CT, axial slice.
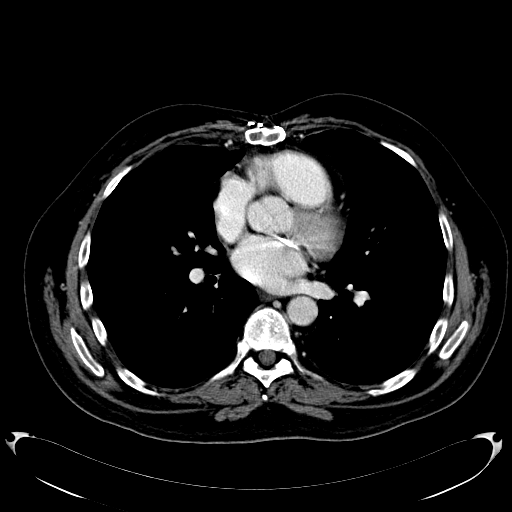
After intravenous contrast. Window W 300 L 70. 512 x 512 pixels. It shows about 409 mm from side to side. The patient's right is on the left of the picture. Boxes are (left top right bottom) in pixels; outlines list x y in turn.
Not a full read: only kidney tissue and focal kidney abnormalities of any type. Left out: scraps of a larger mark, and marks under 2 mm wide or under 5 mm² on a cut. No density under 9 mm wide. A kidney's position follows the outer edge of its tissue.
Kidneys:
No kidney is on this slice, which lies about 10 cm above the level of the kidneys.